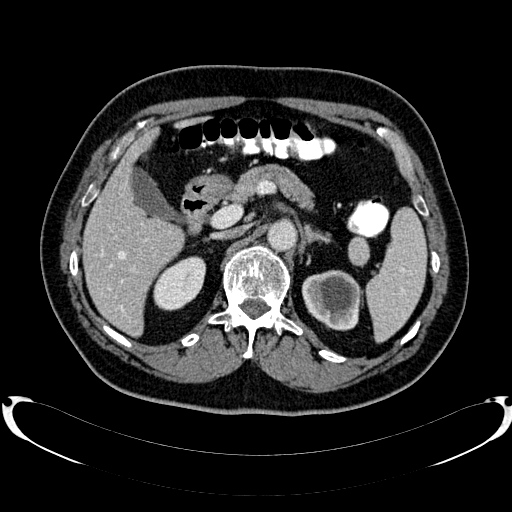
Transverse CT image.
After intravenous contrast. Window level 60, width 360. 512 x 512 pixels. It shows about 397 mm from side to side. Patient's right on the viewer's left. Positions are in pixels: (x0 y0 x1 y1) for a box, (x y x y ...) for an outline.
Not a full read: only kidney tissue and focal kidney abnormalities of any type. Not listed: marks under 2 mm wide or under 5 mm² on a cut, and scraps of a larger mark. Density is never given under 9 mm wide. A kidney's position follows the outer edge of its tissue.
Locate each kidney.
Right kidney (153 256 206 311), cut through its upper pole. Left kidney tissue: (300 269 362 332); the slice crosses its upper pole.
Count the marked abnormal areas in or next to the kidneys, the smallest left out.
None.
No focal abnormality is marked in either kidney on this image.